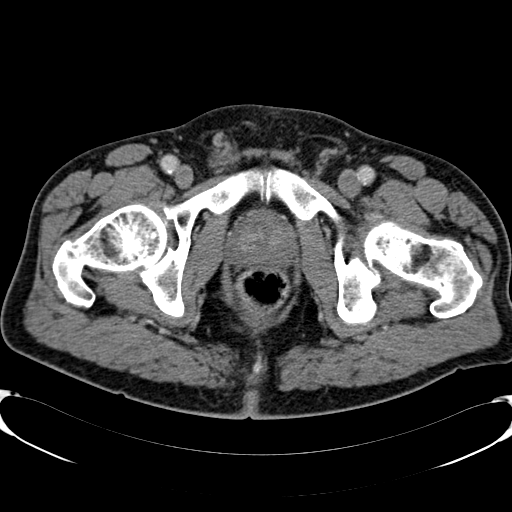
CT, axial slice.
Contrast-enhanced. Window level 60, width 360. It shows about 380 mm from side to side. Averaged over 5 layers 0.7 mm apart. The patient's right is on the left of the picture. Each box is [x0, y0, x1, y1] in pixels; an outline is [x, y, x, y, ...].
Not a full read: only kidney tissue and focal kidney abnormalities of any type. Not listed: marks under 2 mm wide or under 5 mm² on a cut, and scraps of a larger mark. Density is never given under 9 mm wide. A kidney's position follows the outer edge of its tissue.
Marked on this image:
No kidney is on this slice, which lies roughly 18 cm below the level of the kidneys.